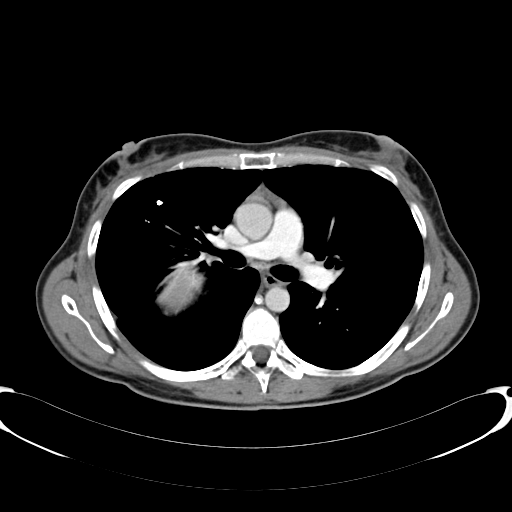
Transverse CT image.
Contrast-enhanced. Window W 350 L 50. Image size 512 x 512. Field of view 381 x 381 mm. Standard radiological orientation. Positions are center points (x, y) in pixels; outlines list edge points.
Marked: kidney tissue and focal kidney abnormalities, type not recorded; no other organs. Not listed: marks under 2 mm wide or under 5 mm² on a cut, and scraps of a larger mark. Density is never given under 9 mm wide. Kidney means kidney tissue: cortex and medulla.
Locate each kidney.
No kidney is on this slice, which lies roughly 14 cm above the level of the kidneys.
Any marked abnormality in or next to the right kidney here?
No.
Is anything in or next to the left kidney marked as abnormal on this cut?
No.